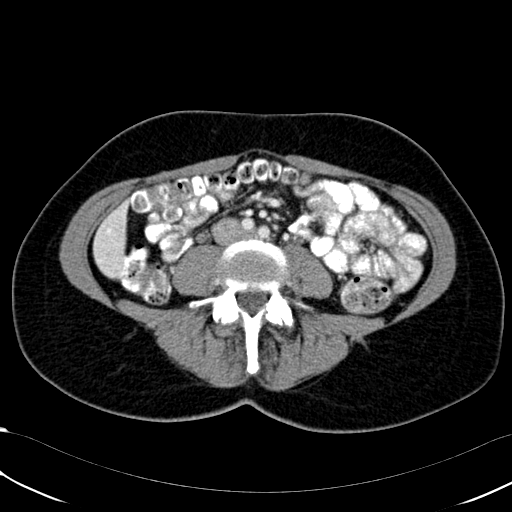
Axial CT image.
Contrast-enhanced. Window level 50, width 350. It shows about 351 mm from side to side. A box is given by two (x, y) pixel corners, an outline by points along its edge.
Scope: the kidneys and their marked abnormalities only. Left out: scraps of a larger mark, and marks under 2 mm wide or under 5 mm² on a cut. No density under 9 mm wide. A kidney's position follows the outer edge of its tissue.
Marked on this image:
No kidney is on this slice, which lies less than 3 cm below the level of the kidneys.